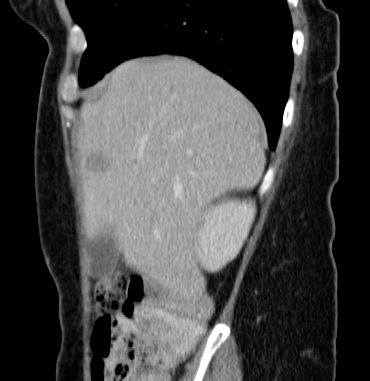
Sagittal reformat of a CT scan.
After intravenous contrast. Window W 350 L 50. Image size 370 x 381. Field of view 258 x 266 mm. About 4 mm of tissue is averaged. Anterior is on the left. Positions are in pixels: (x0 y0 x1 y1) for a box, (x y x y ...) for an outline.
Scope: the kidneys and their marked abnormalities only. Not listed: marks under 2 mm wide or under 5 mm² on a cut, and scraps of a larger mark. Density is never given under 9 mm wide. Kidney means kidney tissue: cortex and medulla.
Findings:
The right renal parenchyma is at (195 198 257 274).
The right kidney shows no marked focal lesion here.